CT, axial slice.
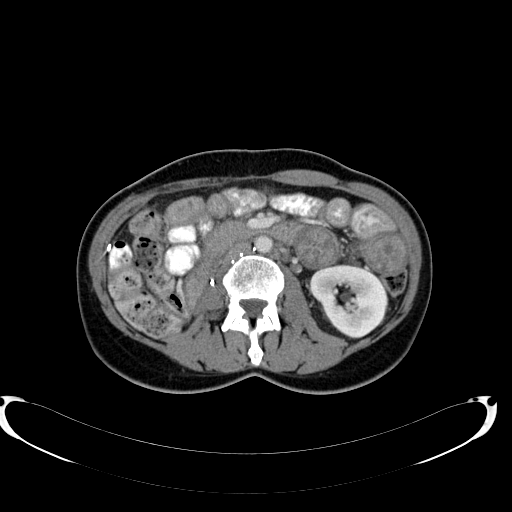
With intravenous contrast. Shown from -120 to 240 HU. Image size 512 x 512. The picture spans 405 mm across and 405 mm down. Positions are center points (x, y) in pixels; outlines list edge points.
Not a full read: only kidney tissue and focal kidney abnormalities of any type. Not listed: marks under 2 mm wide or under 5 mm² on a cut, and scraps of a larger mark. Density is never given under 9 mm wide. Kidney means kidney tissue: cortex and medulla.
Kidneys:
The right kidney is absent. Left kidney tissue: outline (336, 266) (351, 266) (365, 270) (377, 277) (385, 290) (387, 295) (387, 304) (385, 308) (384, 317) (378, 326) (366, 335) (360, 337) (352, 337) (339, 330) (331, 322) (322, 302) (315, 298) (312, 293) (311, 279) (315, 273) (320, 270).
The left kidney shows no marked focal lesion here.